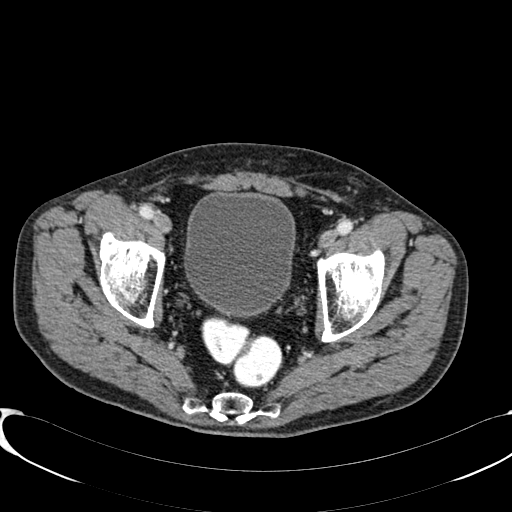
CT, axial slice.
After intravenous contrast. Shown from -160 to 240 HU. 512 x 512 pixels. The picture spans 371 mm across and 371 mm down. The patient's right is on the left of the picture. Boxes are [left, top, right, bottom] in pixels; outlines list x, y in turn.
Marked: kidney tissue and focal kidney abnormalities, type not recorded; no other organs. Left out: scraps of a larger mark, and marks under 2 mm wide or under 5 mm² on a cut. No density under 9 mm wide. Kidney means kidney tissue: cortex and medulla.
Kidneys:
The slice lies below the level of the kidneys, by roughly 15 cm; no kidney tissue is cut.